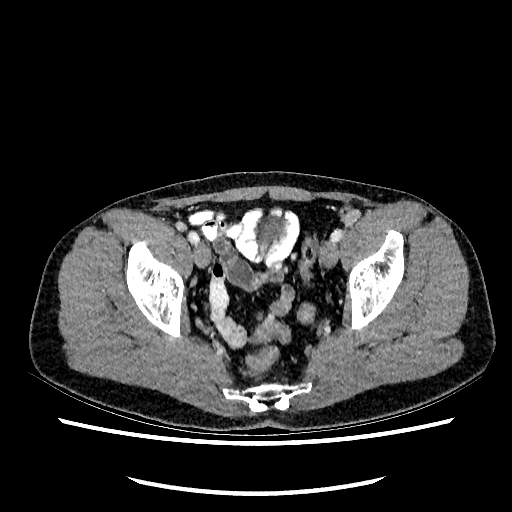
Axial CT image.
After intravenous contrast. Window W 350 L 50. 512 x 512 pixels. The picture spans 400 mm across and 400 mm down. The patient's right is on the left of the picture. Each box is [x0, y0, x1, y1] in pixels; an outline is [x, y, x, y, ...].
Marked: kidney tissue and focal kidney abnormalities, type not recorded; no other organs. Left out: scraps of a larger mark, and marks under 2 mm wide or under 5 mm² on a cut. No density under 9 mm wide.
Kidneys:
This slice is roughly 15 cm below the level of the kidneys and shows no kidney.